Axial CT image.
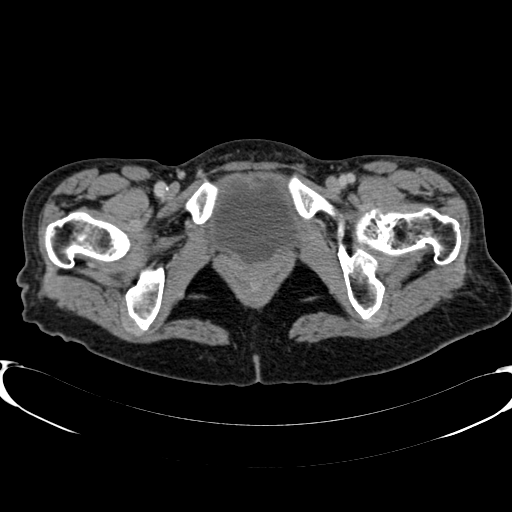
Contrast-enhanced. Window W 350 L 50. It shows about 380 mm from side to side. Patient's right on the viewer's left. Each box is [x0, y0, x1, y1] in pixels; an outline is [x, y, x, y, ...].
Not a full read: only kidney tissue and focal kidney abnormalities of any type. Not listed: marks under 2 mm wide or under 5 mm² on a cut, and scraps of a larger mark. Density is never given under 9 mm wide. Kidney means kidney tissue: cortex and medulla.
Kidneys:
This slice is roughly 17 cm below the level of the kidneys and shows no kidney.